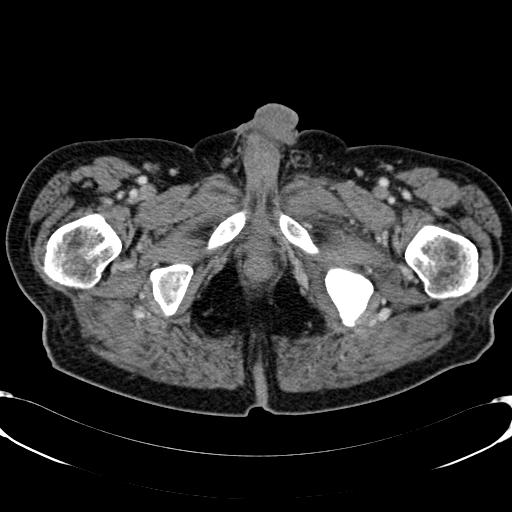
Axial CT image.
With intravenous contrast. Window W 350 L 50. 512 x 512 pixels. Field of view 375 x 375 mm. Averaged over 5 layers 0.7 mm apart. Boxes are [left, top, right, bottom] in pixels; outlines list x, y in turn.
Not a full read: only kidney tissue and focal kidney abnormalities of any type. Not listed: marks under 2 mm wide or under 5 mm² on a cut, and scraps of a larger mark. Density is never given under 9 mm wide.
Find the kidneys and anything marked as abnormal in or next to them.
The slice lies below the level of the kidneys, by about 22 cm; no kidney tissue is cut.